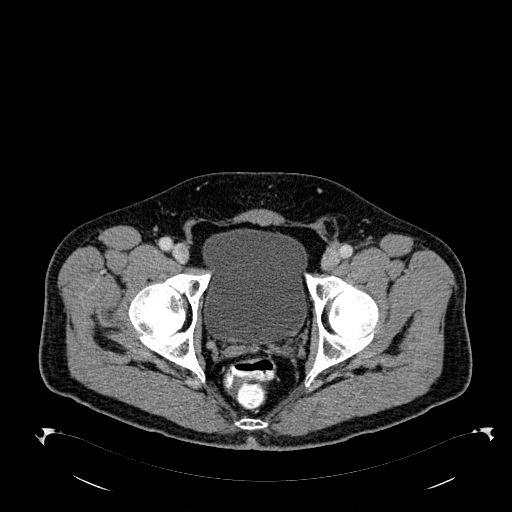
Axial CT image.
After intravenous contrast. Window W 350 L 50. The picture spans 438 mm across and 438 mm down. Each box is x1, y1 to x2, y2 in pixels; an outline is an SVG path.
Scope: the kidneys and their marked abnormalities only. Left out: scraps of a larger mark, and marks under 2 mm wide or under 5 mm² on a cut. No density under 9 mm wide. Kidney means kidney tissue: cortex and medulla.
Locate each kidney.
This slice is roughly 15 cm below the level of the kidneys and shows no kidney.
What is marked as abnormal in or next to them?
None.